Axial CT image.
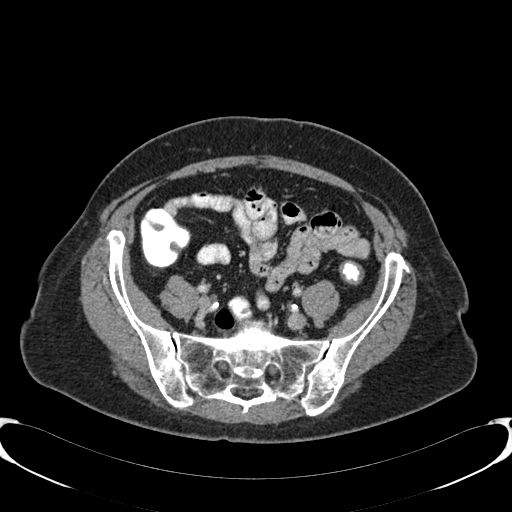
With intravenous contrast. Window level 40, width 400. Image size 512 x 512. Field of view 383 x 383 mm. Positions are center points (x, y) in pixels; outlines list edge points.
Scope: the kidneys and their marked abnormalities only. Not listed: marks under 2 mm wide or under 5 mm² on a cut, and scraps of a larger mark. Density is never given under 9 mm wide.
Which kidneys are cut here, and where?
The slice lies below the level of the kidneys, by about 7 cm; no kidney tissue is cut.
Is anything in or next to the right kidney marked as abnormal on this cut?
No.
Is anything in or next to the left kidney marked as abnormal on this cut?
No.